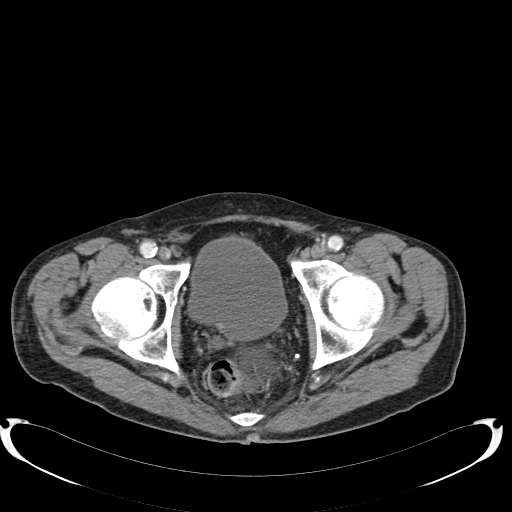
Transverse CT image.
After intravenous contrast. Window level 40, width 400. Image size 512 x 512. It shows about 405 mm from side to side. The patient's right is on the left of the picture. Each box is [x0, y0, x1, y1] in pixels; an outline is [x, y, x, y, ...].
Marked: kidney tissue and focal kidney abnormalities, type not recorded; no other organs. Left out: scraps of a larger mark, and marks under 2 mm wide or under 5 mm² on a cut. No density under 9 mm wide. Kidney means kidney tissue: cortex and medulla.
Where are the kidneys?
No kidney is on this slice, which lies about 15 cm below the level of the kidney.
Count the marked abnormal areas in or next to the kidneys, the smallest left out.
None.